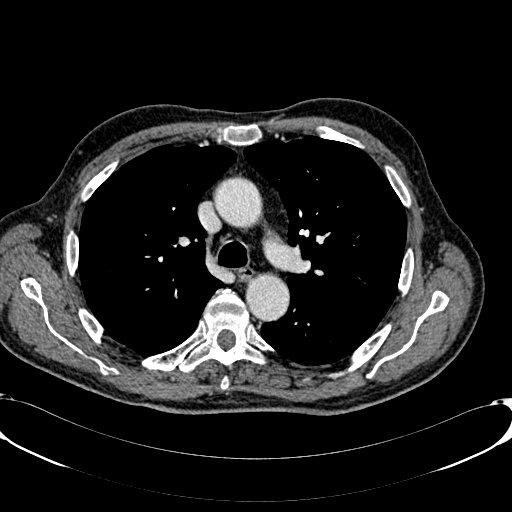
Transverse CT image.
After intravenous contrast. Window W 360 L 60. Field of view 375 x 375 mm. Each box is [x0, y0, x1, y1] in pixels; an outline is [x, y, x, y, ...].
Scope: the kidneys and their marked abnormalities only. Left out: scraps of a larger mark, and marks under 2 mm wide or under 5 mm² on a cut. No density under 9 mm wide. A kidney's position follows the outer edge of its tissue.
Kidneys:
This slice is roughly 18 cm above the level of the kidneys and shows no kidney.